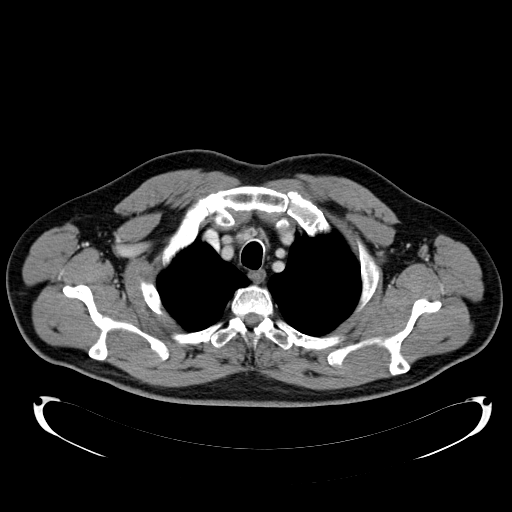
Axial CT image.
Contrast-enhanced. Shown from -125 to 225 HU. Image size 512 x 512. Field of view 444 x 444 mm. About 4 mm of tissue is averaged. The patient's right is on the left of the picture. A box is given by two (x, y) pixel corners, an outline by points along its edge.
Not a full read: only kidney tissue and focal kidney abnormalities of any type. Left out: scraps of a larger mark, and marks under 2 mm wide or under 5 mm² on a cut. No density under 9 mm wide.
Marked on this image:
No kidney is on this slice, which lies roughly 26 cm above the level of the kidneys.